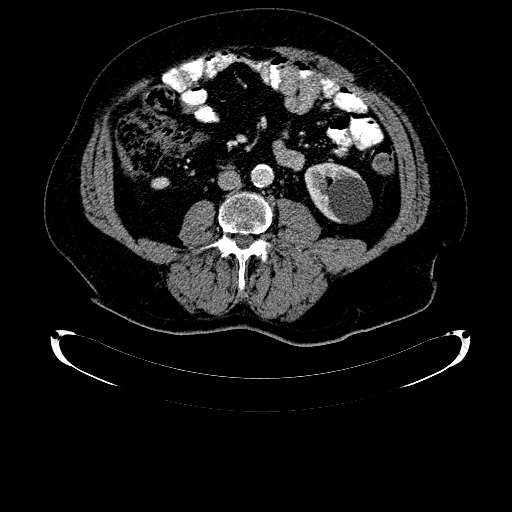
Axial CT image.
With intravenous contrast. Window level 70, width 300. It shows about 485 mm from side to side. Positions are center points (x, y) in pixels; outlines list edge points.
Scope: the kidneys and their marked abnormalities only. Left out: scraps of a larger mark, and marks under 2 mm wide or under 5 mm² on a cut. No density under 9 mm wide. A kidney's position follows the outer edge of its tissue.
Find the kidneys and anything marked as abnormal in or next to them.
Right kidney tissue: outline (158, 176) (168, 177) (171, 181) (171, 185) (167, 189) (162, 190) (153, 189) (151, 187) (152, 179), cut through its lower pole. Left kidney tissue: outline (321, 164) (339, 165) (356, 172) (360, 176) (359, 178) (354, 176) (349, 176) (336, 182) (329, 179) (327, 182) (327, 183) (330, 186) (326, 191) (329, 207) (332, 213) (343, 224) (332, 221) (325, 216) (315, 205) (308, 192) (305, 174) (310, 167), cut through its lower pole.
[{"finding": "focal lesion", "kidney": "left", "site": "posterolateral part", "size": "4.8 x 4.4 cm", "density": "about 5 HU inside, near water density, darker than the nearby kidney tissue (about 100 HU)", "location": "outline (348, 176) (358, 177) (365, 183) (370, 192) (373, 202) (371, 214) (359, 223) (346, 223) (340, 221) (332, 214) (328, 205) (328, 197) (326, 190) (334, 182)"}]
No focal lesion is recorded in the right kidney on this cut.